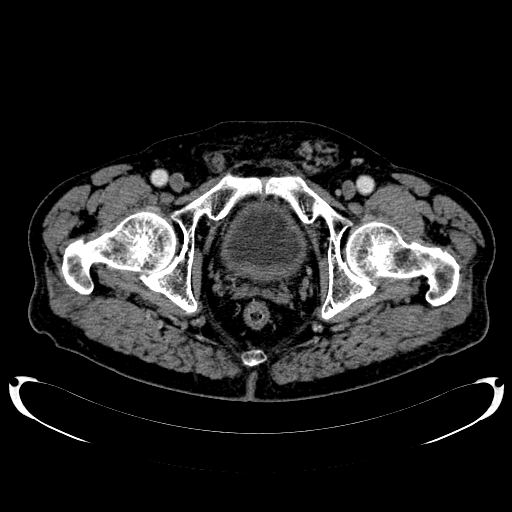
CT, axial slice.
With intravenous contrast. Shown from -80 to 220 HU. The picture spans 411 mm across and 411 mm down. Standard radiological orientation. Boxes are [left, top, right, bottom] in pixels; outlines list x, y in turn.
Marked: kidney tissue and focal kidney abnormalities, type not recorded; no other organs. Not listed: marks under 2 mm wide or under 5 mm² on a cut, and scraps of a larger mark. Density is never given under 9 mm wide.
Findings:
This slice is about 16 cm below the level of the kidneys and shows no kidney.